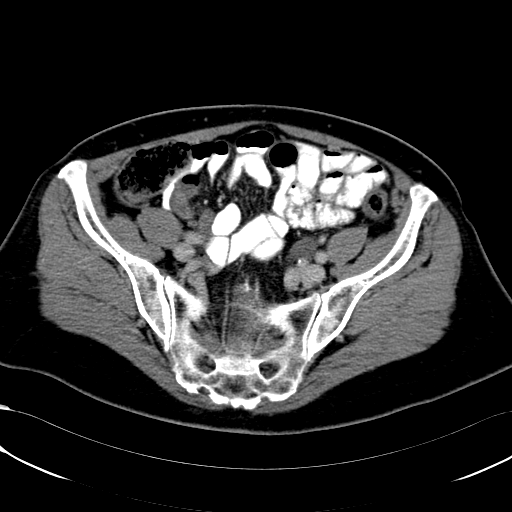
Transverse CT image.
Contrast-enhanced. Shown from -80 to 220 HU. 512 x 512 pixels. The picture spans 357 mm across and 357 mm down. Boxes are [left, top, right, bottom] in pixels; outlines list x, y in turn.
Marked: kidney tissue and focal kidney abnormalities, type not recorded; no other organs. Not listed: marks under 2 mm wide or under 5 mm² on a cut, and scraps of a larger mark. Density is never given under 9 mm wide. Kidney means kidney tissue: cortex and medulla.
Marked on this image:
This slice is roughly 6 cm below the level of the kidneys and shows no kidney.